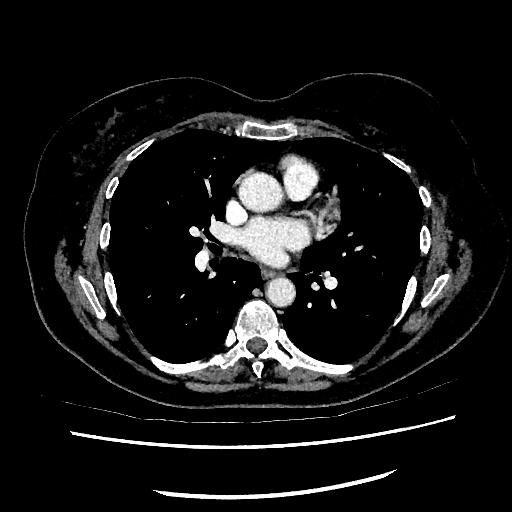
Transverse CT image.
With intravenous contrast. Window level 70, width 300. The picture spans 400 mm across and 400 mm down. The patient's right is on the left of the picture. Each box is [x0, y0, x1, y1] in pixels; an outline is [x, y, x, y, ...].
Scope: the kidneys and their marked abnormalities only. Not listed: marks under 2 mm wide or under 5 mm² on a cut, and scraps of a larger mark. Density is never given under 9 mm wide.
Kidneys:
The slice lies above the level of the kidneys, by about 11 cm; no kidney tissue is cut.